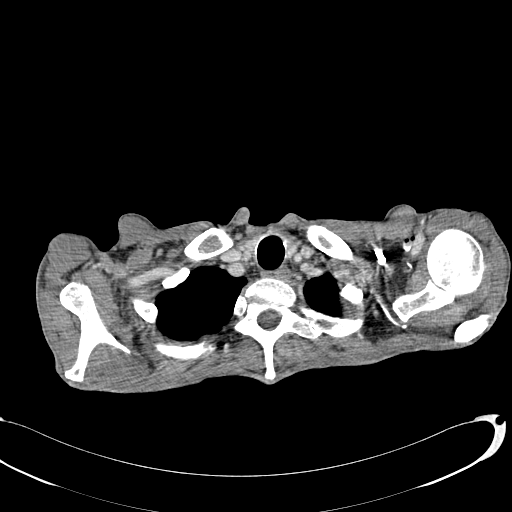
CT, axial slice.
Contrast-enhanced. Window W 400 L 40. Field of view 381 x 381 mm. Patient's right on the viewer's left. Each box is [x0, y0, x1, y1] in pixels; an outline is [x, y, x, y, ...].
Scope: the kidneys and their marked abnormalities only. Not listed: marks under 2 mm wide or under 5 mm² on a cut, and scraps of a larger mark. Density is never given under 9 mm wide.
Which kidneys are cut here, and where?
The slice lies above the level of the kidney, by roughly 31 cm; no kidney tissue is cut.
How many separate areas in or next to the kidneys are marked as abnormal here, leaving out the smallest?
None.